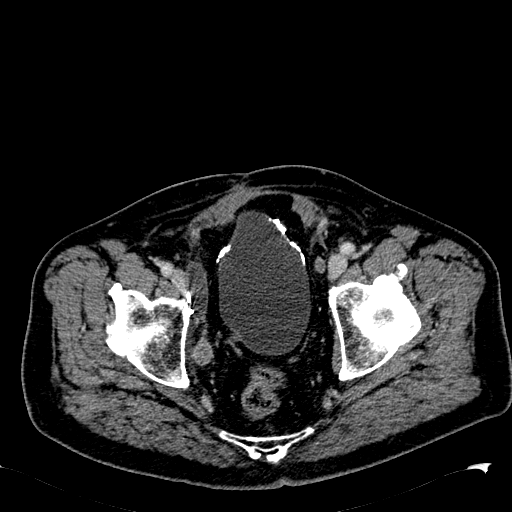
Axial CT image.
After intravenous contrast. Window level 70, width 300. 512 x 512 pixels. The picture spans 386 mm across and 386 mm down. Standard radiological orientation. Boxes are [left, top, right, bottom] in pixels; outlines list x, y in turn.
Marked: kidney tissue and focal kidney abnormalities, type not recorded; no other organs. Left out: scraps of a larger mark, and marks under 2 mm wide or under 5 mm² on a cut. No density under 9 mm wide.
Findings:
No kidney is on this slice, which lies roughly 12 cm below the level of the kidney.